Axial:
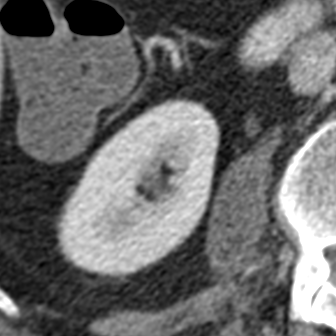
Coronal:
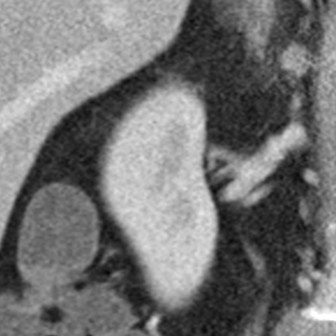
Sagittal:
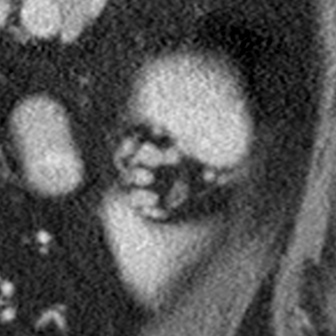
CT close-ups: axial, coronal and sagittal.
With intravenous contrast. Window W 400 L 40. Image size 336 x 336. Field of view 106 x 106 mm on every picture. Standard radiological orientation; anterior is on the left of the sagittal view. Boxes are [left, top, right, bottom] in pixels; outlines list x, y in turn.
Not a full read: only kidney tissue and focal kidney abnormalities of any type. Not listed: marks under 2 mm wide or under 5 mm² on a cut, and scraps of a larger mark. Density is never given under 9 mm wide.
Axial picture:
Right kidney tissue: outline [173, 102, 192, 102, 198, 105, 209, 114, 218, 129, 218, 150, 214, 158, 214, 176, 206, 199, 204, 212, 198, 219, 193, 231, 182, 243, 165, 255, 149, 262, 139, 269, 130, 272, 109, 272, 101, 274, 85, 267, 80, 268, 71, 261, 64, 250, 62, 221, 71, 199, 79, 188, 94, 157, 126, 125, 147, 111].
No focal abnormality is marked in the right kidney on this image.
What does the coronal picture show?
Right kidney tissue: outline [173, 83, 181, 84, 192, 91, 205, 115, 205, 178, 217, 214, 217, 233, 212, 248, 211, 262, 195, 295, 181, 303, 166, 303, 154, 296, 146, 282, 142, 266, 137, 258, 136, 249, 110, 211, 102, 187, 104, 153, 115, 138, 122, 124, 142, 103, 159, 89].
No lesion is recorded in the right kidney on this cut.
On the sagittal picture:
Right kidney tissue: in two parts, outline [113, 194, 122, 196, 154, 226, 160, 228, 193, 229, 199, 235, 197, 243, 188, 250, 171, 272, 150, 292, 141, 292, 130, 281, 118, 261, 117, 249, 102, 209, 107, 198] and outline [168, 55, 190, 55, 201, 63, 217, 64, 221, 72, 236, 87, 237, 97, 249, 114, 248, 134, 251, 140, 247, 152, 234, 164, 229, 166, 214, 166, 198, 159, 188, 152, 175, 137, 167, 134, 160, 128, 152, 126, 136, 114, 134, 105, 137, 97, 137, 89, 151, 68, 159, 63, 164, 56].
The right kidney shows no marked lesion here.